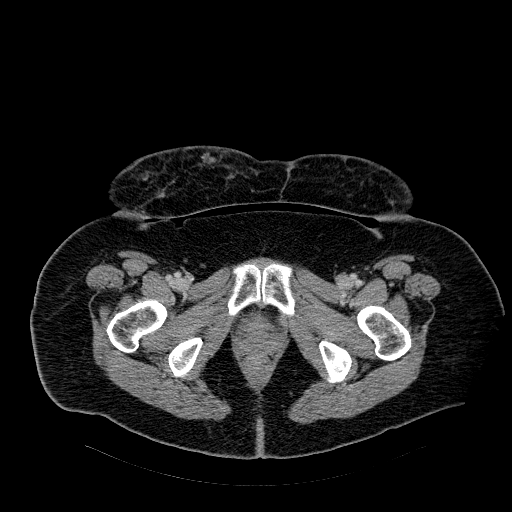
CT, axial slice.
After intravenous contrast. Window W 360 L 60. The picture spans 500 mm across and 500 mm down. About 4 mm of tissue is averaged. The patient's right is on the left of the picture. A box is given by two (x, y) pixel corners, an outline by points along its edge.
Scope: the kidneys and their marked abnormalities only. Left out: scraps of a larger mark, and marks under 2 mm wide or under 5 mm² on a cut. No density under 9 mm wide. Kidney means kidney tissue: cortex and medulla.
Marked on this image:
The slice lies below the level of the kidneys, by about 24 cm; no kidney tissue is cut.